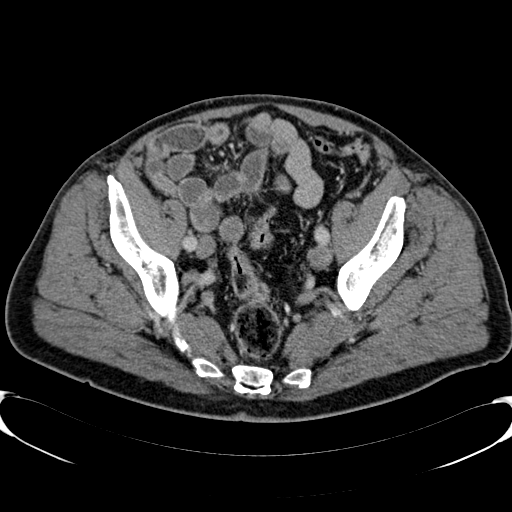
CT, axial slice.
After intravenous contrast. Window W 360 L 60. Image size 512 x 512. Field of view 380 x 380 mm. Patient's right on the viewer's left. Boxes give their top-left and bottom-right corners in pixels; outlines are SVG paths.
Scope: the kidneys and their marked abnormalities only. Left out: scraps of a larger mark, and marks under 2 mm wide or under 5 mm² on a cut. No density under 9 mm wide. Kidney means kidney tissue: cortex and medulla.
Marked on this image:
No kidney is on this slice, which lies roughly 10 cm below the level of the kidneys.